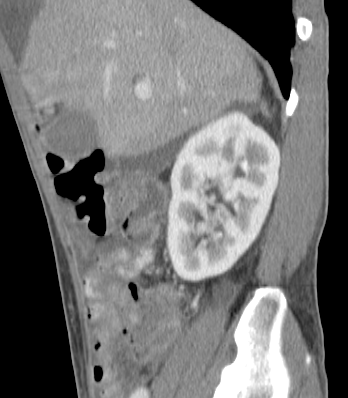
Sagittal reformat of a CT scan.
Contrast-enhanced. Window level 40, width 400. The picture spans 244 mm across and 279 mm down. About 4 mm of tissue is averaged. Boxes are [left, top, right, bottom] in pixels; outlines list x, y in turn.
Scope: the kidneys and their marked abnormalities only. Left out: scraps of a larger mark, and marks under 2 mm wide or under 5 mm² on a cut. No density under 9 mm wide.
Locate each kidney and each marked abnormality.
Right kidney [166, 110, 282, 284].
The right kidney shows no marked abnormality here.